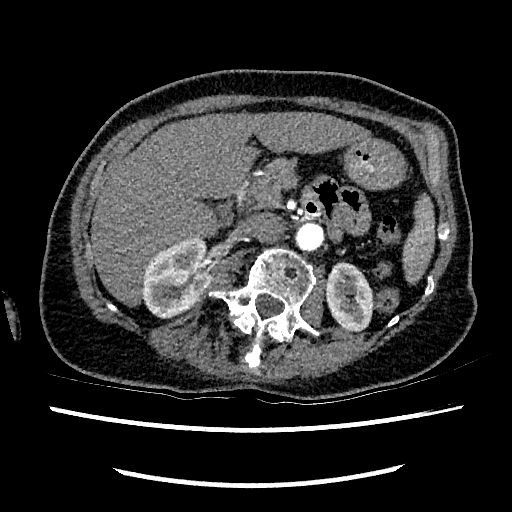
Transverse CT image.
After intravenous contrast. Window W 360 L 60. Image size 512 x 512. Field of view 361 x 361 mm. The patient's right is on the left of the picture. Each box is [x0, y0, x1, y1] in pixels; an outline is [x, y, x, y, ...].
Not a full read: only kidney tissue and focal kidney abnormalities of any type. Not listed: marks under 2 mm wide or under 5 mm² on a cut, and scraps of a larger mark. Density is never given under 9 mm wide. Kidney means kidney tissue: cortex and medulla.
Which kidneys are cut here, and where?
Right kidney tissue: outline [195, 240, 201, 240, 206, 245, 205, 276, 211, 277, 211, 283, 206, 286, 201, 292, 197, 298, 196, 303, 191, 309, 176, 314, 171, 318, 159, 317, 153, 314, 149, 310, 144, 301, 144, 275, 151, 259, 160, 252]. Left kidney tissue: outline [340, 263, 349, 264, 359, 270, 366, 279, 367, 284, 372, 292, 372, 315, 370, 317, 368, 326, 361, 331, 349, 330, 342, 326, 336, 320, 328, 304, 327, 297, 329, 277, 335, 267], cut through its lower pole.
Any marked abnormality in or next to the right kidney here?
No. No focal abnormality is marked in the right kidney on this image.
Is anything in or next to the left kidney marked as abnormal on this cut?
No. The left kidney shows no marked abnormality here.